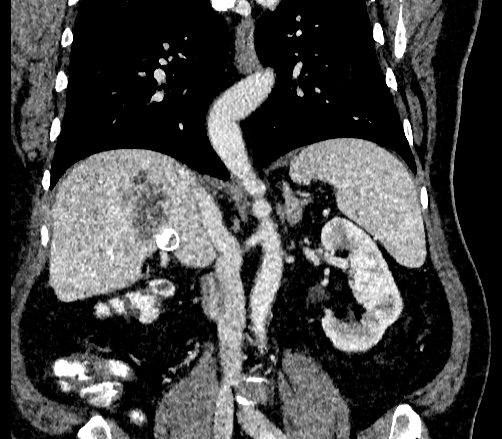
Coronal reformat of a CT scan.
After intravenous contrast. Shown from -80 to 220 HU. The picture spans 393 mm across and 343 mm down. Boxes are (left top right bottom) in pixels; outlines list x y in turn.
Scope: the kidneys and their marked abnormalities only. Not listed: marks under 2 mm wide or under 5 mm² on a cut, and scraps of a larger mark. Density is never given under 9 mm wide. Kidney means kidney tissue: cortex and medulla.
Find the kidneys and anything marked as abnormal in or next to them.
The right kidney is absent. Left kidney (320 216 404 352).
No focal abnormality is marked in the left kidney on this image.